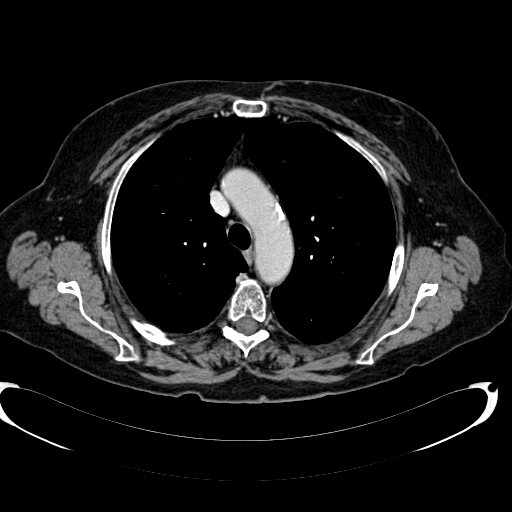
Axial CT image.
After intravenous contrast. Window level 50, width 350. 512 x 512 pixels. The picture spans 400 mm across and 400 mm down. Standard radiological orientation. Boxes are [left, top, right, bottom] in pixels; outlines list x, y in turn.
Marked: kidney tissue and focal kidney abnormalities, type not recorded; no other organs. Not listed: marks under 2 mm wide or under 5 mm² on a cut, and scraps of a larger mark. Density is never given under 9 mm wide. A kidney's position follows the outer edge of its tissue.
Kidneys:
The slice lies above the level of the kidneys, by roughly 22 cm; no kidney tissue is cut.